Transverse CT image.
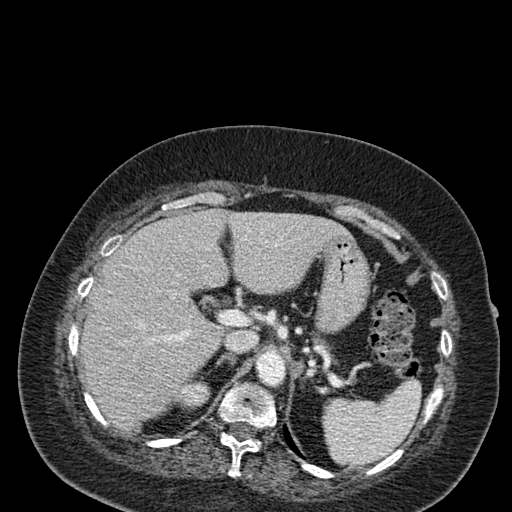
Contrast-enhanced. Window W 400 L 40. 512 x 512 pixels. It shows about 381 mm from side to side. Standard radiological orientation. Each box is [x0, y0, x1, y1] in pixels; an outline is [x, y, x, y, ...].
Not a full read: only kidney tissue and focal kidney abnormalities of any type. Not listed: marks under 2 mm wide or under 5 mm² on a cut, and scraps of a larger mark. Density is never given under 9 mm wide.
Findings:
Right kidney tissue: outline [191, 384, 202, 384, 208, 387, 211, 392, 211, 396, 206, 404, 198, 408, 187, 409, 181, 406, 180, 404, 180, 394, 184, 388], cut through its upper pole. The left kidney ends at about this level.
No focal abnormality is recorded in the right kidney on this cut.